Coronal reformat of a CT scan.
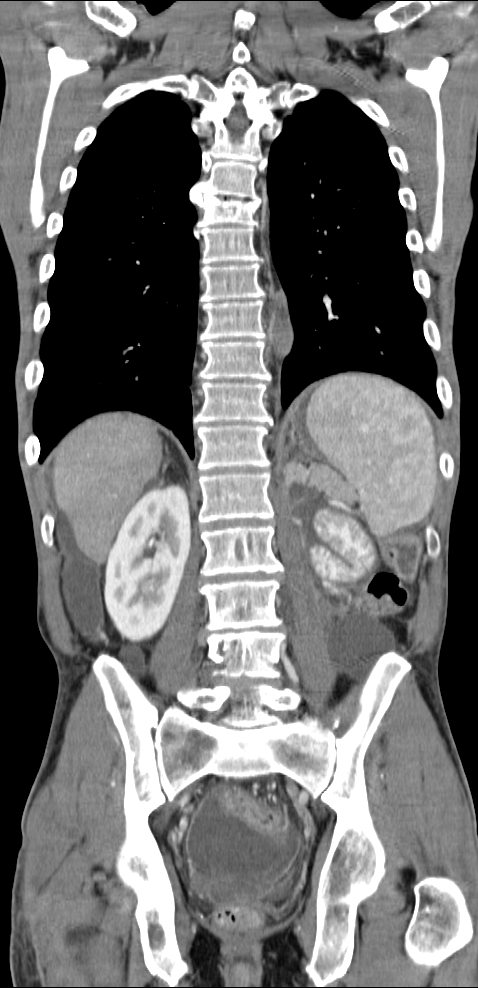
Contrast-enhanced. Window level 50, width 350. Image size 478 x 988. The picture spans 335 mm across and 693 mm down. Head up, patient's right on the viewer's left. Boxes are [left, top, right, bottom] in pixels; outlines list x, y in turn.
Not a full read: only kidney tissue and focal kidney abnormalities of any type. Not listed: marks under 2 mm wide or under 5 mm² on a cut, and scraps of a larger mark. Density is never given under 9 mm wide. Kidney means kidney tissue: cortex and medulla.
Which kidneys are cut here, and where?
Right kidney [102, 484, 192, 644]. There is no left kidney.
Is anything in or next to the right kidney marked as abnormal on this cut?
No. No focal abnormality is marked in the right kidney on this image.
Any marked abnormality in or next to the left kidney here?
No.